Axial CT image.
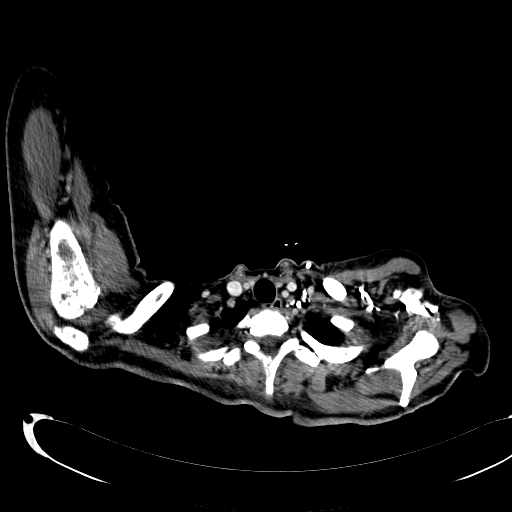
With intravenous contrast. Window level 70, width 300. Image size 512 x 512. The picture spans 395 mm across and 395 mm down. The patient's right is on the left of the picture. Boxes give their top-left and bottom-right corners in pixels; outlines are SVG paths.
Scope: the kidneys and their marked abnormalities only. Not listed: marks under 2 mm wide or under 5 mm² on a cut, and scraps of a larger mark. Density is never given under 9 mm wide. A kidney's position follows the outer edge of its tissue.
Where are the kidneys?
No kidney is on this slice, which lies roughly 21 cm above the level of the kidneys.
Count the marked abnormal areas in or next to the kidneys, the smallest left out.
None.